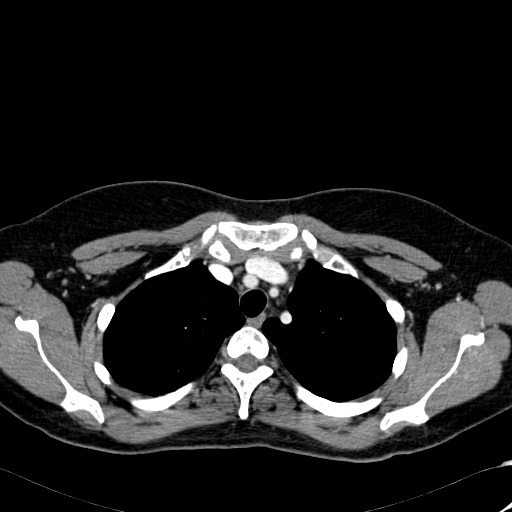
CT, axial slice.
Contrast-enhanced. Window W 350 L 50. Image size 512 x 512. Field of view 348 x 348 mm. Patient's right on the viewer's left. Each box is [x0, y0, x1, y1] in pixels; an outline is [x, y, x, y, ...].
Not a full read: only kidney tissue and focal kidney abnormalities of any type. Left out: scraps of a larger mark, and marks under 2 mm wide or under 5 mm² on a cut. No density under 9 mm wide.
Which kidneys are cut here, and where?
No kidney is on this slice, which lies roughly 21 cm above the level of the kidneys.
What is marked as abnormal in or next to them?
None.